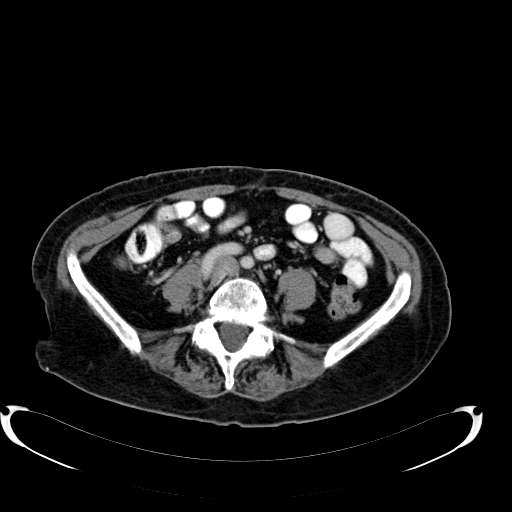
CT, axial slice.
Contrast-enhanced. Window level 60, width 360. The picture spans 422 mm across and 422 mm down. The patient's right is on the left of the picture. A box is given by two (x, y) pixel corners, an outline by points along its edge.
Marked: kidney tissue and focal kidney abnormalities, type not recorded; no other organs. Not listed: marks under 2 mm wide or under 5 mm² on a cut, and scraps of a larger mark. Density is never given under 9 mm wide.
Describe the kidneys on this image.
This slice is about 4 cm below the level of the kidneys and shows no kidney.